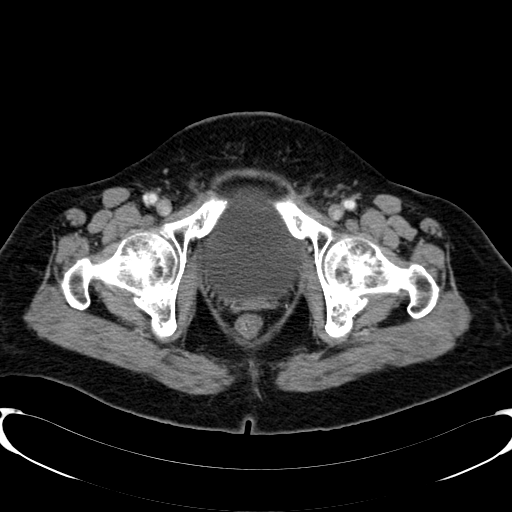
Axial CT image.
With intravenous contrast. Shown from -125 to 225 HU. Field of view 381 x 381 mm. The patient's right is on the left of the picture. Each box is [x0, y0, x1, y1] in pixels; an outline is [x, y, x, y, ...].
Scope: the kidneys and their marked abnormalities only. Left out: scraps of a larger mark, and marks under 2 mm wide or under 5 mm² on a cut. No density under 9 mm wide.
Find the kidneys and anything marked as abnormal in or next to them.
The slice lies below the level of the kidneys, by roughly 17 cm; no kidney tissue is cut.